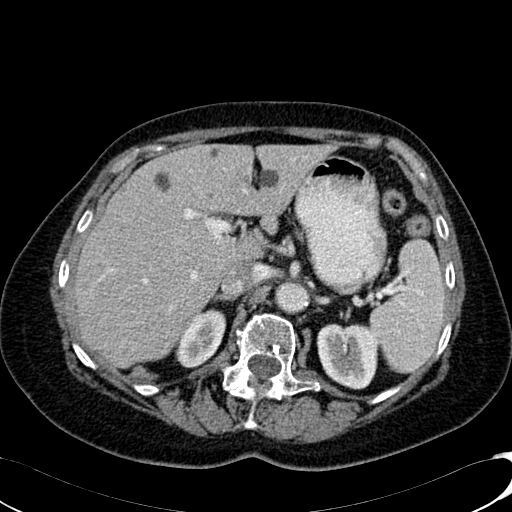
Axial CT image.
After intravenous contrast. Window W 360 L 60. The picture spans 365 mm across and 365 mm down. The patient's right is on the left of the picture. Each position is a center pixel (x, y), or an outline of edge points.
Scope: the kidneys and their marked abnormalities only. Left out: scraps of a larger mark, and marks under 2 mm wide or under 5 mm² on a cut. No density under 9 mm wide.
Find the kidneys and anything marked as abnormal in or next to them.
Right kidney tissue: outline (208, 311) (217, 311) (218, 313) (222, 314) (225, 320) (225, 330) (223, 332) (222, 341) (220, 342) (220, 345) (217, 347) (216, 352) (210, 357) (208, 361) (196, 366) (195, 368) (187, 368) (178, 361) (178, 345) (180, 344) (182, 335) (184, 334) (188, 325) (194, 320) (194, 318) (198, 314) (207, 313), at the level of its upper third. Left kidney tissue: outline (335, 324) (343, 328) (350, 327) (351, 325) (359, 325) (360, 327) (365, 327) (371, 331) (376, 332) (377, 356) (375, 376) (370, 381) (368, 386) (364, 387) (363, 389) (351, 389) (350, 387) (335, 382) (327, 375) (323, 368) (323, 364) (321, 363) (320, 357) (318, 355) (318, 332) (327, 325), at the level of its upper third.
The left kidney shows no marked lesion here.